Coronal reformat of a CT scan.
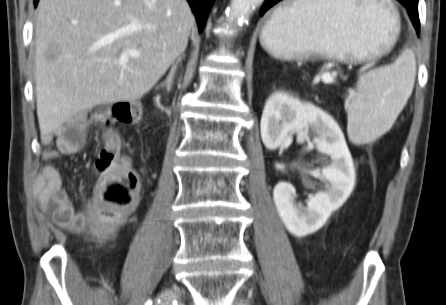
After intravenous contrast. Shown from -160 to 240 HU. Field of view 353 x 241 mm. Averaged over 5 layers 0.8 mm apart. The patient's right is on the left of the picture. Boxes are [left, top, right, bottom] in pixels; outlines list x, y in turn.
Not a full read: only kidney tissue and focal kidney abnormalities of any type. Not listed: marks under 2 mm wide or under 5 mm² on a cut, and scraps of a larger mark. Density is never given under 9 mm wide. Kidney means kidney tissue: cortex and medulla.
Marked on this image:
The right renal fossa holds no kidney. Left kidney tissue: outline [275, 92, 285, 92, 303, 101, 307, 101, 321, 108, 331, 115, 336, 120, 345, 136, 353, 164, 355, 166, 356, 180, 351, 195, 346, 202, 331, 216, 321, 229, 308, 237, 296, 237, 291, 234, 286, 228, 276, 206, 273, 190, 275, 185, 279, 182, 289, 182, 293, 185, 295, 189, 297, 201, 299, 203, 305, 205, 310, 194, 321, 191, 326, 186, 326, 182, 324, 180, 322, 169, 328, 161, 328, 157, 325, 154, 322, 154, 318, 151, 317, 147, 313, 143, 314, 136, 311, 133, 310, 133, 304, 141, 300, 141, 294, 134, 292, 136, 291, 140, 285, 141, 278, 149, 275, 150, 270, 150, 265, 146, 262, 141, 260, 132, 262, 113, 268, 98].
The left kidney has a focal lesion of 11 by 8 mm, middle third, at [313, 151, 329, 162].
7 by 6 mm focal lesion of the left kidney, lateral part, at [325, 136, 336, 144].